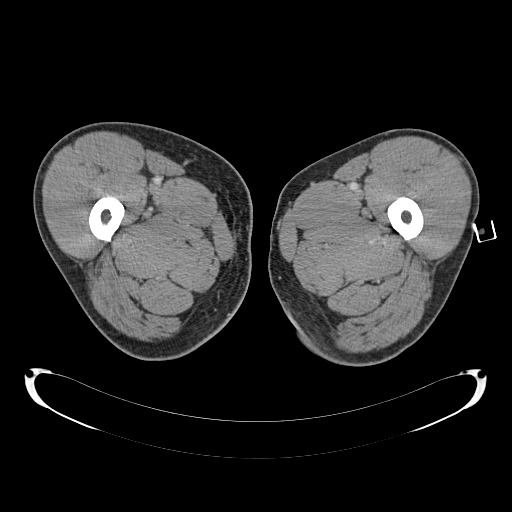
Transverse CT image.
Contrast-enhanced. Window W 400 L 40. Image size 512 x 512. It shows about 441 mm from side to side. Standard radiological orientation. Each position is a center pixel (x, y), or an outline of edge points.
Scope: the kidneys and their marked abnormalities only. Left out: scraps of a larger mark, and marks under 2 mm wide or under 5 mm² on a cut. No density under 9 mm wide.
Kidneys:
No kidney is on this slice, which lies about 27 cm below the level of the kidneys.